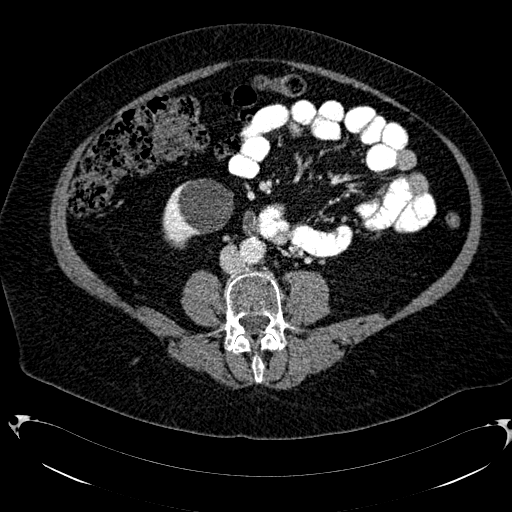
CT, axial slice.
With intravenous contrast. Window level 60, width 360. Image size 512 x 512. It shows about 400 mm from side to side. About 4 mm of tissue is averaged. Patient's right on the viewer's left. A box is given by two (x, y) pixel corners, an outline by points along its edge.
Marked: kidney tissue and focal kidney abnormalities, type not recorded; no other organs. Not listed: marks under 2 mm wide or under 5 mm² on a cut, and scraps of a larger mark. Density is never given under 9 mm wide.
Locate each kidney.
Right kidney tissue: outline (185, 184) (186, 185) (179, 195) (179, 210) (185, 221) (192, 228) (198, 230) (199, 233) (193, 234) (184, 245) (179, 246) (167, 238) (165, 231) (165, 215) (166, 207) (171, 195) (177, 188). No left kidney on this image.
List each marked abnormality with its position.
- The right kidney has an abnormality of 44 x 40 mm, anteromedial part, outline (196, 180) (207, 180) (218, 183) (222, 185) (231, 194) (233, 198) (233, 211) (231, 217) (226, 221) (222, 227) (217, 230) (198, 231) (191, 228) (185, 222) (179, 211) (179, 194) (188, 183); average density 5 HU, close to water in density.